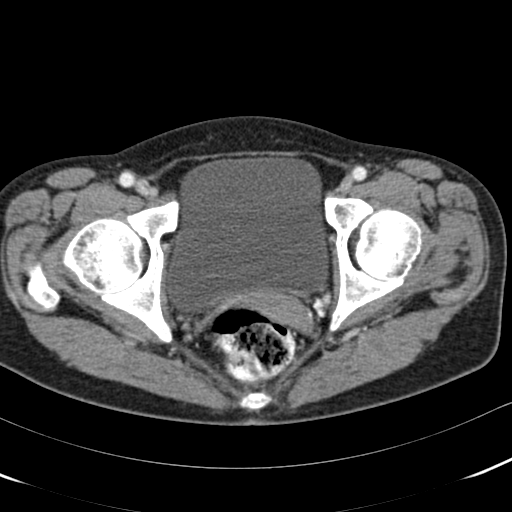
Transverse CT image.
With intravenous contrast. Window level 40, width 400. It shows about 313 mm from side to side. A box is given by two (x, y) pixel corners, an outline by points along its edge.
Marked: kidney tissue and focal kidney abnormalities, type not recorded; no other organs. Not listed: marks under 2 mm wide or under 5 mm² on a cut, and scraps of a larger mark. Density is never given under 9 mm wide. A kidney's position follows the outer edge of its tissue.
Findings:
No kidney is on this slice, which lies about 17 cm below the level of the kidneys.